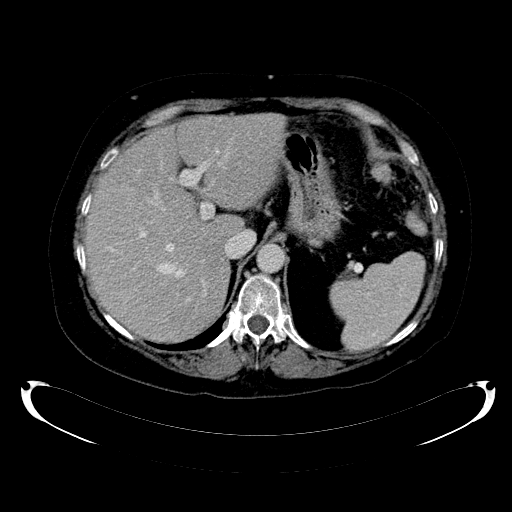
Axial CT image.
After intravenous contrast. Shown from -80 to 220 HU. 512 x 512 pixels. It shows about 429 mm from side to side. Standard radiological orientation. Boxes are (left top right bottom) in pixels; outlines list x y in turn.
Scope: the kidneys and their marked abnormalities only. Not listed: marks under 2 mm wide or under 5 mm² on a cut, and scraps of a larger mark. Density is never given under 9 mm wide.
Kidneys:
No kidney is on this slice, which lies less than 3 cm above the level of the kidney.